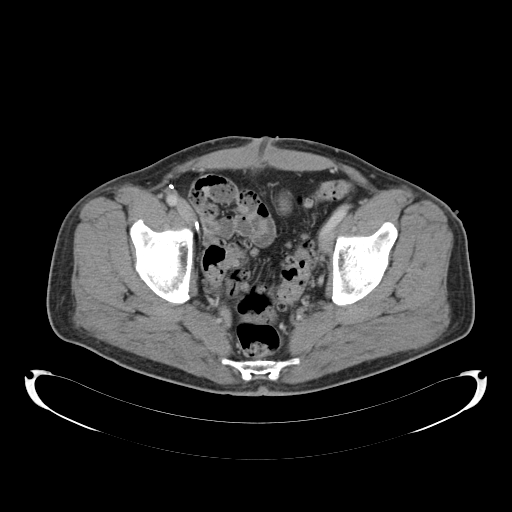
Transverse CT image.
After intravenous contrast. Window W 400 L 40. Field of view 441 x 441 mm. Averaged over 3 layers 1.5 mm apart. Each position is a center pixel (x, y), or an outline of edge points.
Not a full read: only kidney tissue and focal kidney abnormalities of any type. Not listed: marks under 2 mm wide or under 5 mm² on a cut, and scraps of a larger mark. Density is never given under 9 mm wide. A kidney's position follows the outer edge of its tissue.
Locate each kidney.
The slice lies below the level of the kidneys, by roughly 12 cm; no kidney tissue is cut.
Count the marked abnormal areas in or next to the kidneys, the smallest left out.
None.